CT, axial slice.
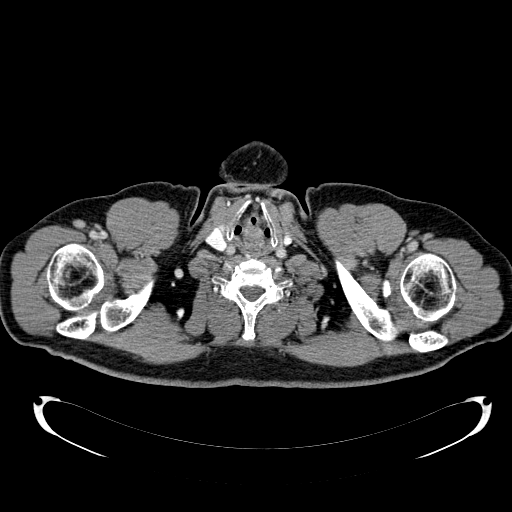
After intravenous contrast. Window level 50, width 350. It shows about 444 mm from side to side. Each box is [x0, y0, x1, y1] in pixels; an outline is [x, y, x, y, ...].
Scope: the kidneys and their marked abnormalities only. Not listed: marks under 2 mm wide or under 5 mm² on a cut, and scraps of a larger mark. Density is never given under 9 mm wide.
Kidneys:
The slice lies above the level of the kidneys, by roughly 31 cm; no kidney tissue is cut.